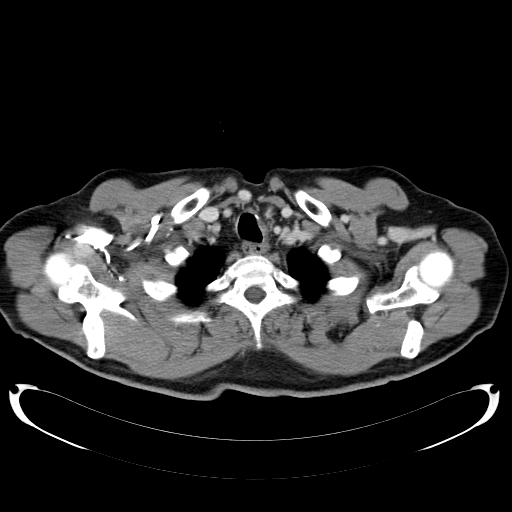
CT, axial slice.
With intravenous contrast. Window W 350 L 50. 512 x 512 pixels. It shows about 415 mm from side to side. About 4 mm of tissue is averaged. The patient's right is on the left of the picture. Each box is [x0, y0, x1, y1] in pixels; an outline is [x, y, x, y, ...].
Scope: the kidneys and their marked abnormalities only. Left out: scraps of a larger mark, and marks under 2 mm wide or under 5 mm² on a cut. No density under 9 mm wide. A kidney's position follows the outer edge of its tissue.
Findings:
No kidney is on this slice, which lies about 24 cm above the level of the kidneys.